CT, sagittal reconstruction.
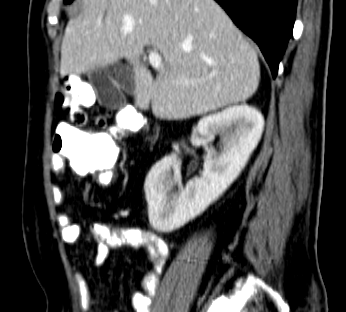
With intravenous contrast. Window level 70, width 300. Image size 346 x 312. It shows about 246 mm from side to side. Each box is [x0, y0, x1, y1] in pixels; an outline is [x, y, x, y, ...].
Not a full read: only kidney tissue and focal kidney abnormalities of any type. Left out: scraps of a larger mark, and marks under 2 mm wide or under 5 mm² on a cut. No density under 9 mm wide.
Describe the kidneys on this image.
Right kidney [142, 103, 267, 235].
No focal abnormality is marked in the right kidney on this image.